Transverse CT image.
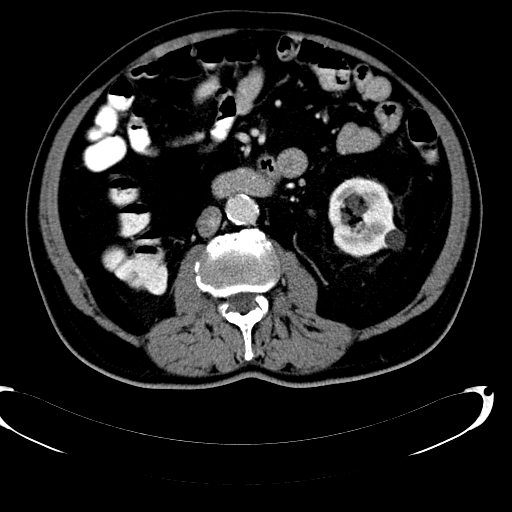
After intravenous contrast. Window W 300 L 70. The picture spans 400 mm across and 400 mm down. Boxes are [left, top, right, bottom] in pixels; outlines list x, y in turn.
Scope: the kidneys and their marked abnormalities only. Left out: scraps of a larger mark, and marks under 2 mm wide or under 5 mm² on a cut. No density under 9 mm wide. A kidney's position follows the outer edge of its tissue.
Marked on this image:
The right kidney is absent. Left kidney tissue: outline [351, 179, 367, 179, 380, 184, 387, 192, 389, 199, 393, 205, 393, 220, 396, 230, 390, 232, 385, 238, 385, 241, 388, 247, 385, 247, 373, 254, 365, 256, 354, 256, 341, 250, 336, 245, 334, 238, 334, 226, 330, 222, 328, 215, 330, 197, 331, 199, 335, 189, 346, 180].
| Finding and side | Description | Size on this cut | Attenuation | Position |
|---|---|---|---|---|
| focal lesion, left kidney | posterolateral part | 1.6 x 1.5 cm | attenuation near 0 HU, near water density | [384, 229, 406, 251] |